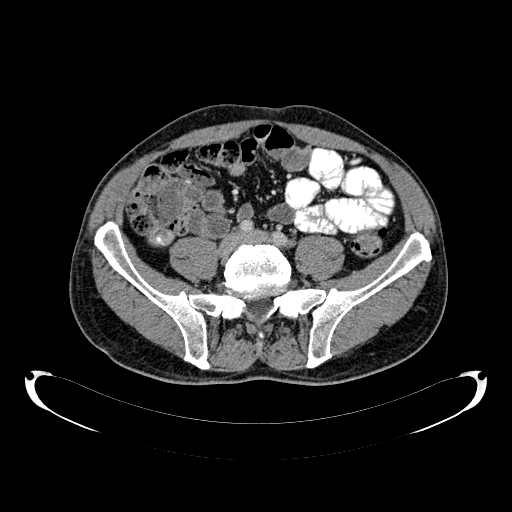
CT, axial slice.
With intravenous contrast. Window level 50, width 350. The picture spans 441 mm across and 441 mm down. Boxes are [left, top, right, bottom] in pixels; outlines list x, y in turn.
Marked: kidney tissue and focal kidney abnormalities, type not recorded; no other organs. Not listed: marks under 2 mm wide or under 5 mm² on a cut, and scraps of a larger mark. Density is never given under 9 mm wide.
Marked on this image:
This slice is roughly 4 cm below the level of the kidneys and shows no kidney.